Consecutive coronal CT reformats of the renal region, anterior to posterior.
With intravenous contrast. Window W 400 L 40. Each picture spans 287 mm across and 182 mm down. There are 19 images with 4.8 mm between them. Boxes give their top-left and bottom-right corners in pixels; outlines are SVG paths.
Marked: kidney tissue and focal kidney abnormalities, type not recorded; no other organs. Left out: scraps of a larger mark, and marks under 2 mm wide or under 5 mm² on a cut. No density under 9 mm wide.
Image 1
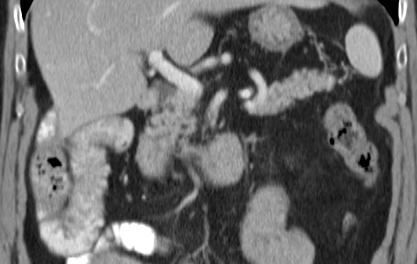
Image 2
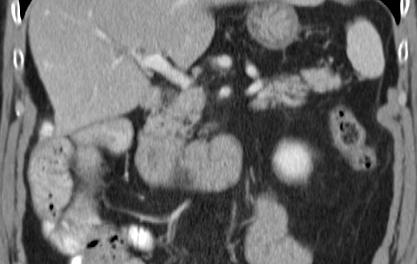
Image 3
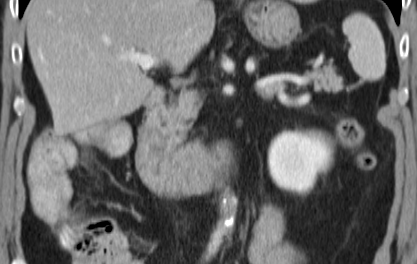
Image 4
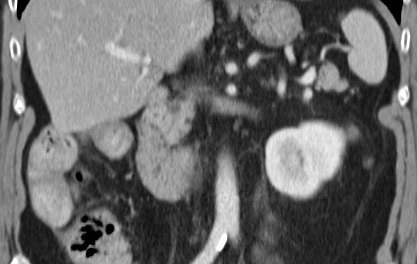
Left kidney: first seen on image 2. No focal abnormality is marked on images 1 to 4.
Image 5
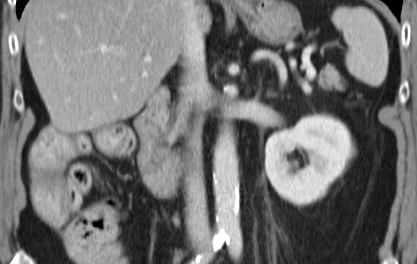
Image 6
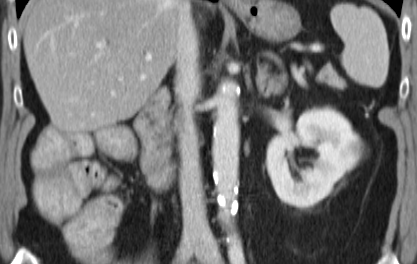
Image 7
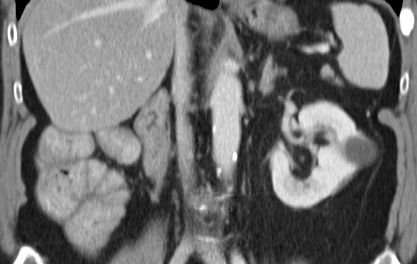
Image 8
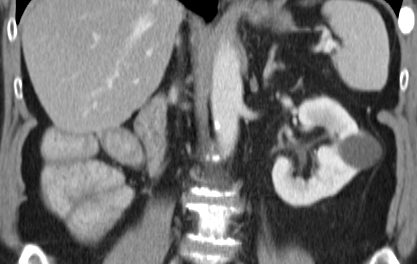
On image 7, left kidney outline M315 102H332L340 107L362 134L360 136L350 137L346 141L341 150L346 158L357 166V171L331 196L326 197L308 209H296L290 205H287L280 199L273 188L271 157L274 149L281 146L290 158L293 166L291 175L294 179L302 181L312 175L319 157V151L328 142L324 139L323 133L321 131L313 137L306 136L303 133V128L300 124L299 115L303 107Z. The left kidney shows a focal abnormality that goes on past image 8.
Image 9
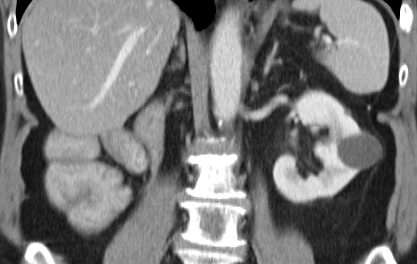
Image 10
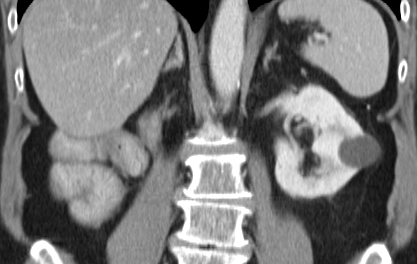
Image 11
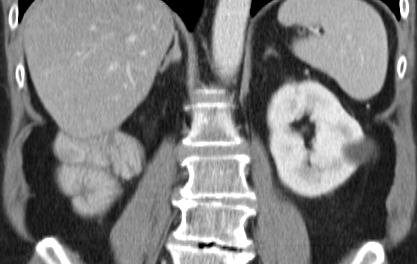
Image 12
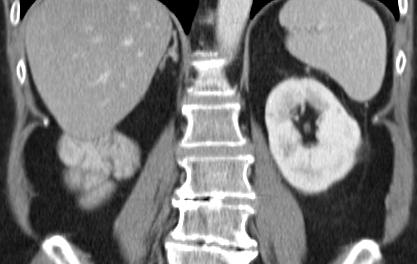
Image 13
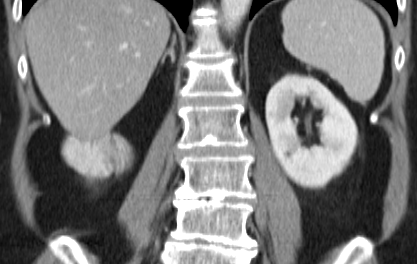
On image 9, left kidney outline M311 90L325 91L339 100L344 108L362 129L360 133H356L342 140H339L337 143L338 155L342 162L350 168H356L359 171L344 188L334 196H321L316 199L307 201H294L286 198L282 193L276 183L273 171L274 164L278 157L283 152H289L295 156L300 176L303 179H318L321 175L320 172L323 166L319 156L315 150L316 146L327 137L328 133L324 129L307 124L299 117L295 109L296 102L306 92Z. Focal abnormality of the left kidney, lateral part, at the junction of the lower pole and mid portion, 3.2 x 2.8 cm, on images 6 to 11, widest on image 9 at x1=336 y1=128 x2=384 y2=171; mean about 10 HU, near water density. Focal abnormality of the left kidney, posteromedial mid portion, 0.7 x 0.6 cm, on image 13 at x1=284 y1=150 x2=293 y2=158.
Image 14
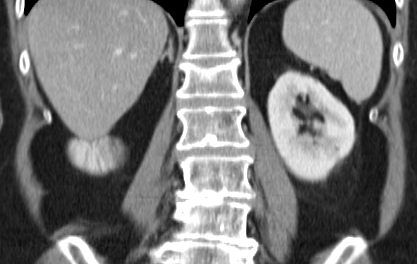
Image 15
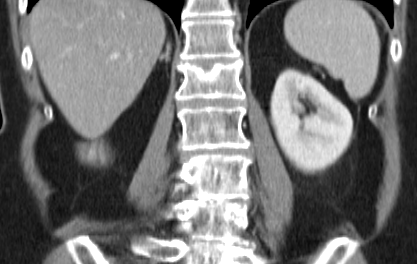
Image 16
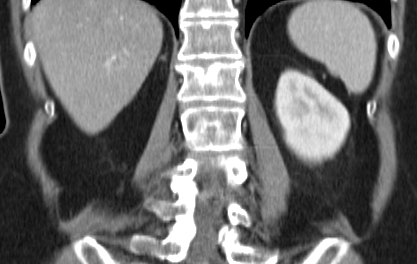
On image 14, left kidney x1=266 y1=69 x2=358 y2=182.
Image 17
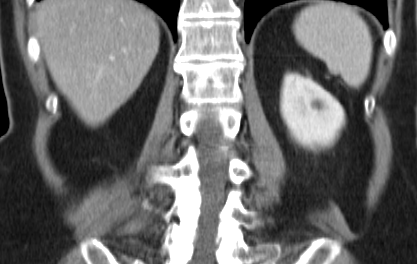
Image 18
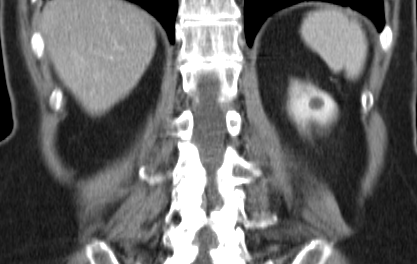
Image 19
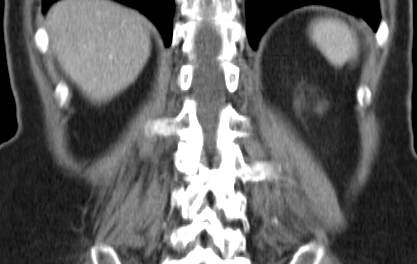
Image 18: left kidney x1=287 y1=80 x2=337 y2=128. Focal abnormality of the left kidney, posterior upper pole, 1.0 x 0.9 cm, seen from image 17 to 18; on image 18 it is at x1=308 y1=96 x2=325 y2=112; mean about 5 HU, near water density, lower than the kidney tissue beside it (about 165 HU). Left kidney: last seen on image 18.
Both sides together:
The right renal fossa holds no kidney.
The left kidney measures about 10.5 cm from pole to pole (tissue volume about 180 mL), with three marked focal abnormalities seen on these images.